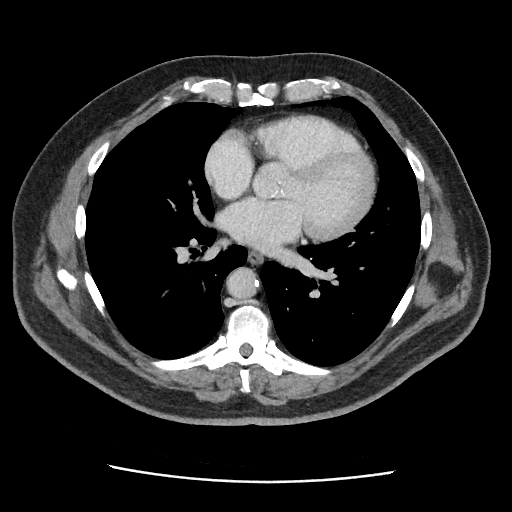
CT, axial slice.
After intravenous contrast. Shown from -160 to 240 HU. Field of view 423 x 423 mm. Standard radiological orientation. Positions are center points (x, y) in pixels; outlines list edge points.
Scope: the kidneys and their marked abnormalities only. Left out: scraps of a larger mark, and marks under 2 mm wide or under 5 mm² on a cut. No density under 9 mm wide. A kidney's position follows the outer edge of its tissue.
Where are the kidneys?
This slice is about 11 cm above the level of the kidneys and shows no kidney.
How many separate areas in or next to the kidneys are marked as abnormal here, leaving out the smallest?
None.